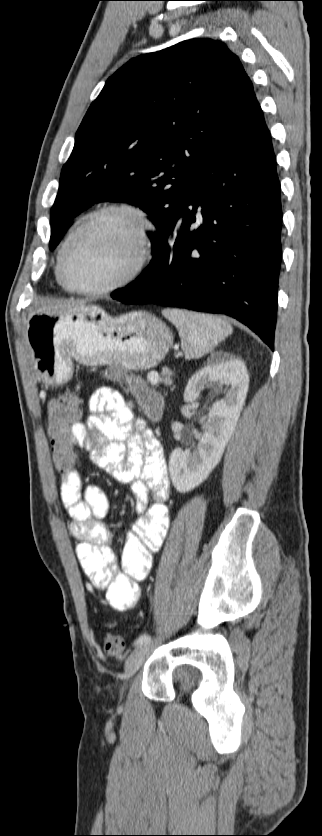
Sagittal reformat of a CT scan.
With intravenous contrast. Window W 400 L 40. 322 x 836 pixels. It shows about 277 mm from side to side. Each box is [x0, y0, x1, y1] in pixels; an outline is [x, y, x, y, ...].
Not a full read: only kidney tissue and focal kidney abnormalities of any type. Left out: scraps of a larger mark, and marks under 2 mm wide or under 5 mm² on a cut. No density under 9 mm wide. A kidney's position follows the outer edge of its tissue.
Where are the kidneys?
Left kidney tissue: outline [227, 352, 230, 352, 236, 357, 241, 357, 246, 364, 249, 374, 248, 390, 243, 409, 237, 421, 233, 435, 229, 440, 225, 451, 222, 454, 217, 465, 203, 482, 201, 482, 197, 486, 188, 491, 179, 491, 175, 488, 170, 479, 170, 455, 175, 448, 191, 449, 196, 446, 199, 434, 203, 430, 203, 423, 208, 411, 218, 399, 224, 396, 228, 387, 227, 385, 223, 385, 220, 388, 205, 388, 201, 393, 201, 399, 198, 406, 193, 408, 187, 406, 184, 402, 184, 392, 186, 385, 191, 376, 196, 371, 204, 367, 206, 364, 217, 364, 219, 362, 228, 360, 229, 356].
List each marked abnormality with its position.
- Focal lesion of the left kidney, upper third, 21 by 11 mm, at [206, 349, 231, 367]; average density 30 HU, lower than the kidney tissue beside it (about 120 HU).